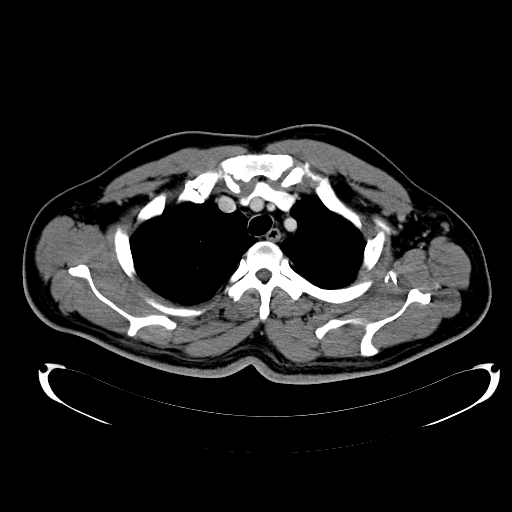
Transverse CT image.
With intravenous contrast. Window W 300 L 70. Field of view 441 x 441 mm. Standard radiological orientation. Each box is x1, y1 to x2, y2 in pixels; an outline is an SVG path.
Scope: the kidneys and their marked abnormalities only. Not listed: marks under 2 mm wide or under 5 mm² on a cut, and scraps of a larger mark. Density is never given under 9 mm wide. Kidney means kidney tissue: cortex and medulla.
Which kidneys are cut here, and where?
This slice is about 21 cm above the level of the kidneys and shows no kidney.
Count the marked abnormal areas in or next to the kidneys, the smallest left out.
None.